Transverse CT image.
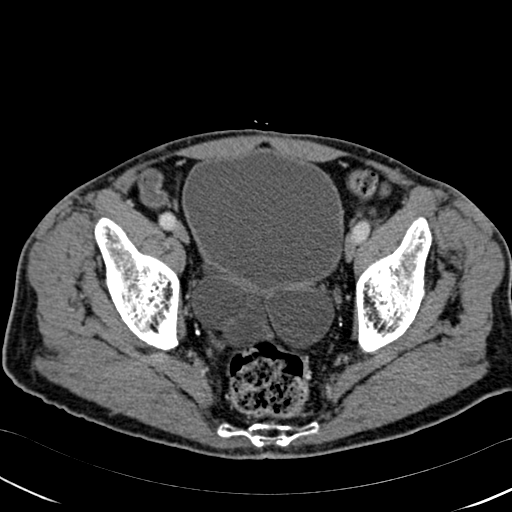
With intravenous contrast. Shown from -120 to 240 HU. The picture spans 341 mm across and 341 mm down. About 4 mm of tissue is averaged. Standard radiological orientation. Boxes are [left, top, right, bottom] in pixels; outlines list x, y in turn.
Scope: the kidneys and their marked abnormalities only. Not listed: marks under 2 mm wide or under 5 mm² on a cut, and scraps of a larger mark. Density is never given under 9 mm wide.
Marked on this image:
The slice lies below the level of the kidneys, by roughly 15 cm; no kidney tissue is cut.